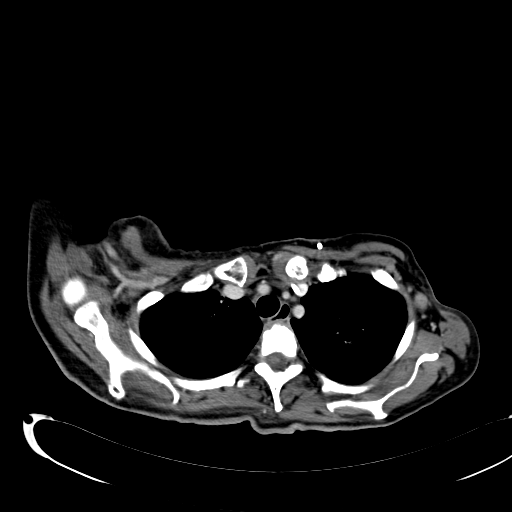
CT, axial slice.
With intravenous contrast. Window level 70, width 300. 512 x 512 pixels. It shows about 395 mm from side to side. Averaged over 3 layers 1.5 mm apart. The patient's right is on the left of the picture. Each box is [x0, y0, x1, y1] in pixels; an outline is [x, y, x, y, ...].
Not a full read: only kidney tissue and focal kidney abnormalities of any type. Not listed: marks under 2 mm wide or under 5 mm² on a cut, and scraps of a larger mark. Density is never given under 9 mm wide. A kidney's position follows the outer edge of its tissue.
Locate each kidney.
The slice lies above the level of the kidneys, by roughly 18 cm; no kidney tissue is cut.
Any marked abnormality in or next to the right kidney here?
No.
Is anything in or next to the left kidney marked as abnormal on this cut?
No.